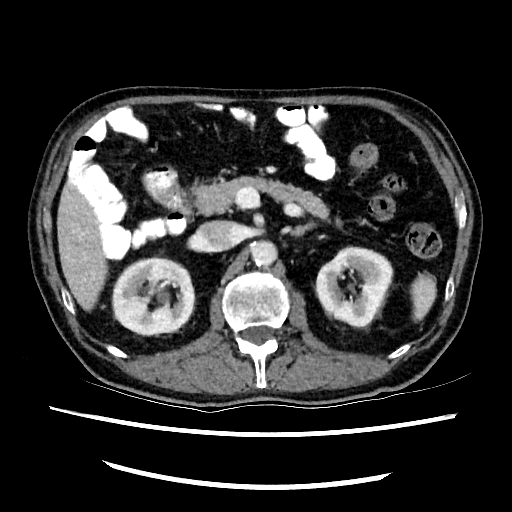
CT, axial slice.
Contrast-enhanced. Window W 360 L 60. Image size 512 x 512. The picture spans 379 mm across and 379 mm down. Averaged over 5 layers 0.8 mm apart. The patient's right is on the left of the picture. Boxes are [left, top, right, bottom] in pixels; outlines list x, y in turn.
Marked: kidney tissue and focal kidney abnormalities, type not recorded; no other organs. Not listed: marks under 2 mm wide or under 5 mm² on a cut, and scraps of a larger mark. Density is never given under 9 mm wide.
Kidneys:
Right kidney tissue: outline [150, 258, 168, 259, 184, 267, 189, 274, 190, 280, 192, 281, 193, 289, 195, 290, 195, 300, 192, 315, 190, 316, 188, 322, 184, 326, 179, 328, 177, 331, 164, 332, 163, 334, 155, 336, 145, 336, 140, 335, 137, 332, 128, 330, 116, 319, 115, 312, 113, 311, 113, 289, 115, 288, 116, 282, 118, 281, 119, 277, 122, 275, 124, 270, 128, 266, 133, 265, 136, 262, 142, 261, 143, 259]. Left kidney tissue: outline [347, 247, 359, 247, 360, 249, 372, 250, 375, 253, 382, 255, 392, 266, 392, 280, 390, 281, 388, 289, 386, 290, 384, 299, 382, 300, 380, 307, 378, 308, 372, 322, 365, 327, 354, 327, 348, 323, 342, 322, 341, 320, 335, 319, 330, 313, 328, 313, 324, 309, 322, 302, 317, 296, 316, 282, 317, 274, 320, 271, 320, 269, 326, 263, 330, 262, 340, 250, 346, 249].
No lesion is recorded in either kidney on this cut.